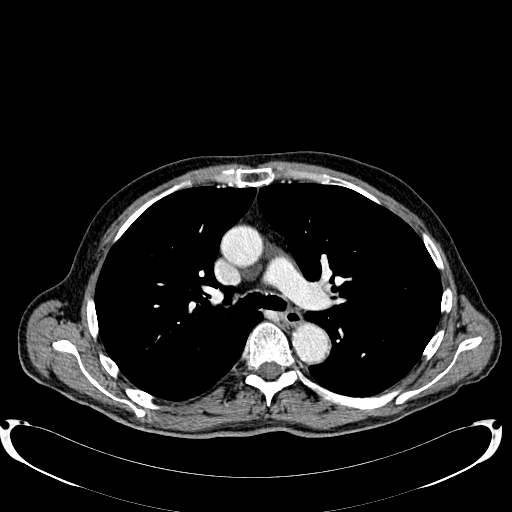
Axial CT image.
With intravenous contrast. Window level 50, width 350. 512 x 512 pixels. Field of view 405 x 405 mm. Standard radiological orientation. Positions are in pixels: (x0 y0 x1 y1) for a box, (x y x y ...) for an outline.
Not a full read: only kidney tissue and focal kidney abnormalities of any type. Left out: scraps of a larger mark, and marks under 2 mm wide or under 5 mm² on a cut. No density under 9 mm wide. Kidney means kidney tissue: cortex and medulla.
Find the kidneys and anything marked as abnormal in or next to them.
This slice is roughly 18 cm above the level of the kidney and shows no kidney.